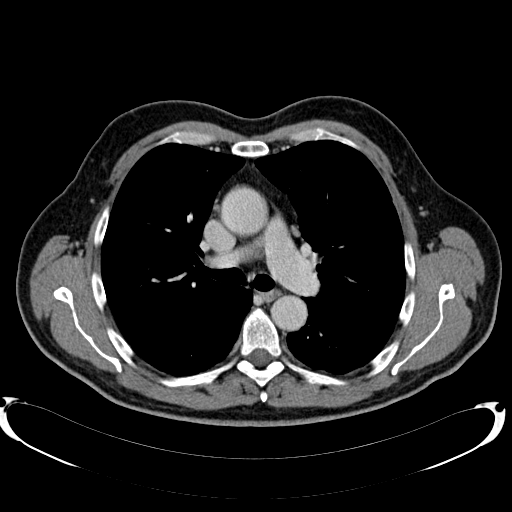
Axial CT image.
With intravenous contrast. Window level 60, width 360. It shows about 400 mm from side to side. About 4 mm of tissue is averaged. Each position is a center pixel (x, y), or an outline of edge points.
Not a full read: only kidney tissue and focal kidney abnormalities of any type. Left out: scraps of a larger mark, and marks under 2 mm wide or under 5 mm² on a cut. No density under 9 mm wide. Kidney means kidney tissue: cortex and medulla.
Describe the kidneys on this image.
This slice is roughly 14 cm above the level of the kidneys and shows no kidney.